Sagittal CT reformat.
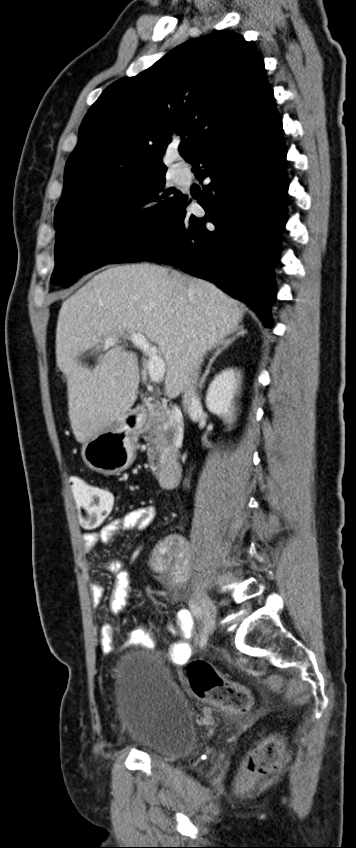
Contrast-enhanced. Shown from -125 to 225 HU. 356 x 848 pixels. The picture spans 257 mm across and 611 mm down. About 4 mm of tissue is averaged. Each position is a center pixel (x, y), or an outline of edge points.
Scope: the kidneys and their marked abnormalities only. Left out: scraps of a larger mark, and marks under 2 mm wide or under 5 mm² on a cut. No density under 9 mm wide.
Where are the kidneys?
Right kidney tissue: outline (229, 369) (236, 370) (241, 373) (241, 384) (239, 386) (239, 393) (238, 397) (235, 400) (235, 422) (234, 427) (231, 428) (218, 415) (211, 412) (207, 408) (205, 402) (206, 393) (210, 383) (216, 375).
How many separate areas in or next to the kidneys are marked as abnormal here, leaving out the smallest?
None.
No focal abnormality is marked in the right kidney on this image.